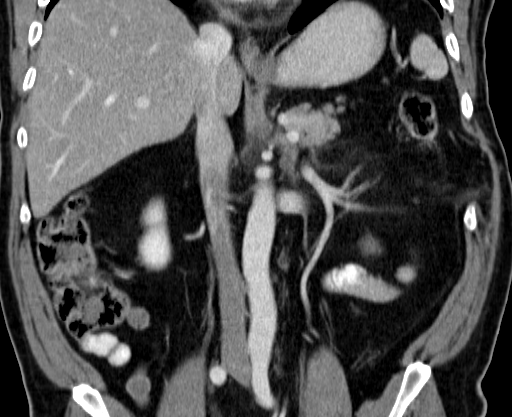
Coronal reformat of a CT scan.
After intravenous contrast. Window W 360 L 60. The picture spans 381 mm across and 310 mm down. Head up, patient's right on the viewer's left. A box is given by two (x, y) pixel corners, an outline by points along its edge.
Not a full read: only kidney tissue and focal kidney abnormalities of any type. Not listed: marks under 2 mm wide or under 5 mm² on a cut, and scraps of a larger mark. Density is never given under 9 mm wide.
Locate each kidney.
Right kidney tissue: outline (153, 204) (161, 204) (163, 206) (164, 225) (168, 241) (168, 258) (165, 264) (159, 268) (153, 268) (145, 262) (141, 249) (142, 243) (150, 228) (146, 221) (146, 214). Left kidney (365, 238)-(377, 252).
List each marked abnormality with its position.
The right kidney shows no marked abnormality here.